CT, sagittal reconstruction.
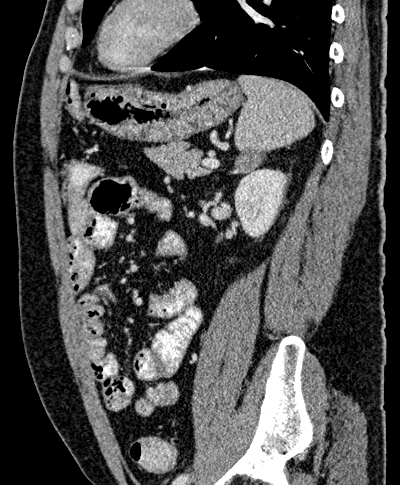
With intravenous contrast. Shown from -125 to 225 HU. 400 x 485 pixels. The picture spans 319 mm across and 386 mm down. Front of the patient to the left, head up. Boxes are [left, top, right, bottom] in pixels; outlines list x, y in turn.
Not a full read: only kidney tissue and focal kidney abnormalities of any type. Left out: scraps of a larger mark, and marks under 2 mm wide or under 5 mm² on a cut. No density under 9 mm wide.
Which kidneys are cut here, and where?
The left renal parenchyma is at [233, 168, 289, 240].
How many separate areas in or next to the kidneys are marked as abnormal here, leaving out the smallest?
None.
The left kidney shows no marked lesion here.